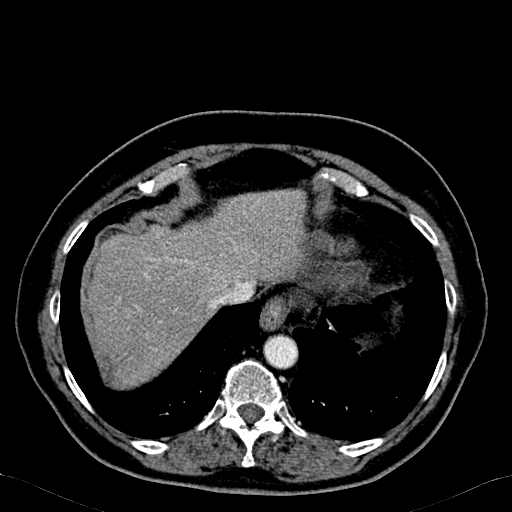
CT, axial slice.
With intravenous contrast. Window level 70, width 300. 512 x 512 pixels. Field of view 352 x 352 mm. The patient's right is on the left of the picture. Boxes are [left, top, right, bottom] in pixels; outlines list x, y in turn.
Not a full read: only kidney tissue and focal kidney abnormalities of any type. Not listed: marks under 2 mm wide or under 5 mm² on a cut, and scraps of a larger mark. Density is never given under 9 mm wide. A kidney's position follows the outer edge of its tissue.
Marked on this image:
The slice lies above the level of the kidney, by about 6 cm; no kidney tissue is cut.